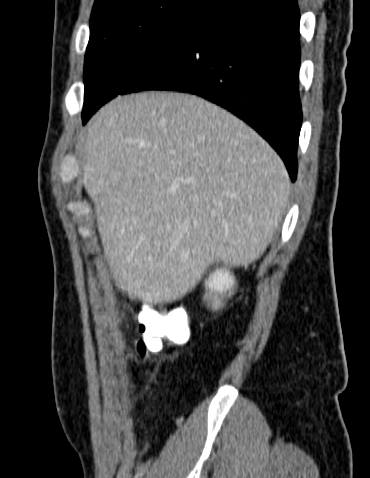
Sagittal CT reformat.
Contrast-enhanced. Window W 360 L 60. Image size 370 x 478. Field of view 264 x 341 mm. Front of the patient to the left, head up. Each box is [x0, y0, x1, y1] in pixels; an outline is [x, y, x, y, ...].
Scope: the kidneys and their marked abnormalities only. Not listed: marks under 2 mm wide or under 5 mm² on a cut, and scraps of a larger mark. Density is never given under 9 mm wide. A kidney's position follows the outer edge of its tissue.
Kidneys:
The right renal parenchyma is at [203, 267, 238, 311].
No focal abnormality is marked in the right kidney on this image.